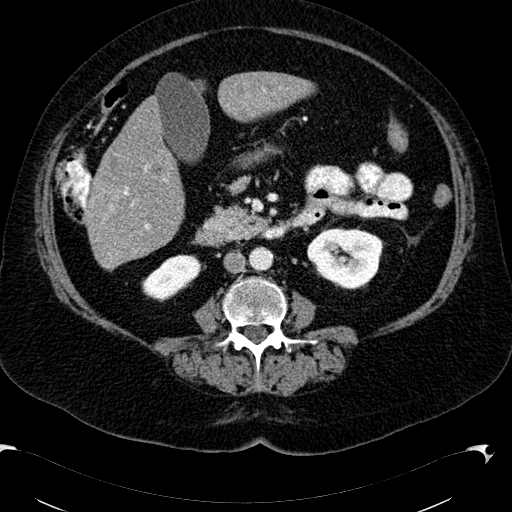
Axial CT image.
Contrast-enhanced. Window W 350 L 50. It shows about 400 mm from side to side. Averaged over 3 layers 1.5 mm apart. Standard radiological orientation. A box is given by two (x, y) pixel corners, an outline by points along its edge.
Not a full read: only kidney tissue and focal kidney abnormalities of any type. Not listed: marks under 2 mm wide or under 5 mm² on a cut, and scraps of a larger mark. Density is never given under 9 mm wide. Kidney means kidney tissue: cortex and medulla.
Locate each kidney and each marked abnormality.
Right kidney tissue: outline (177, 256) (195, 257) (198, 263) (200, 264) (200, 273) (186, 287) (180, 289) (172, 297) (166, 298) (165, 300) (160, 300) (159, 298) (150, 296) (145, 289) (145, 283) (148, 276) (160, 268) (164, 262) (170, 258); the slice crosses its lower pole. Left kidney tissue: outline (330, 229) (361, 230) (362, 232) (369, 233) (372, 236) (382, 240) (382, 250) (380, 254) (378, 271) (369, 282) (362, 285) (361, 287) (343, 287) (342, 285) (325, 278) (324, 275) (321, 273) (319, 267) (308, 257) (308, 246) (312, 241) (325, 230), at the level of its lower pole.
No focal abnormality is marked in either kidney on this image.